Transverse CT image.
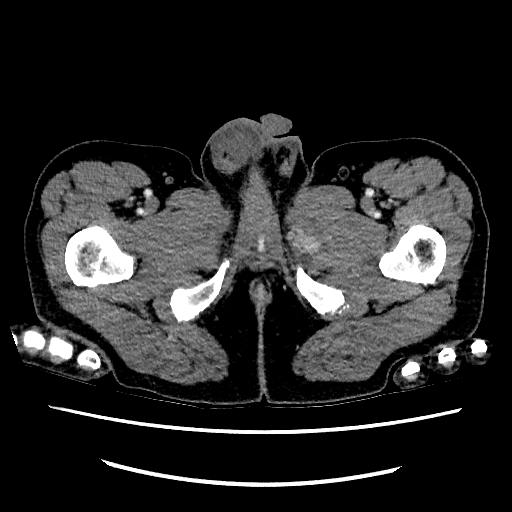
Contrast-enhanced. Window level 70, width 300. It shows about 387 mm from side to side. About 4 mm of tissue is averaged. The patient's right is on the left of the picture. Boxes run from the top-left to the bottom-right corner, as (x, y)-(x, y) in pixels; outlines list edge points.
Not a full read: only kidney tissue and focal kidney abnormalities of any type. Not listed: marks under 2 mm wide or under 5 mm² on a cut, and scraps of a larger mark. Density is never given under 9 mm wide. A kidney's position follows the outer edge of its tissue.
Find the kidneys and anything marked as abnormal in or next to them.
No kidney is on this slice, which lies about 25 cm below the level of the kidney.